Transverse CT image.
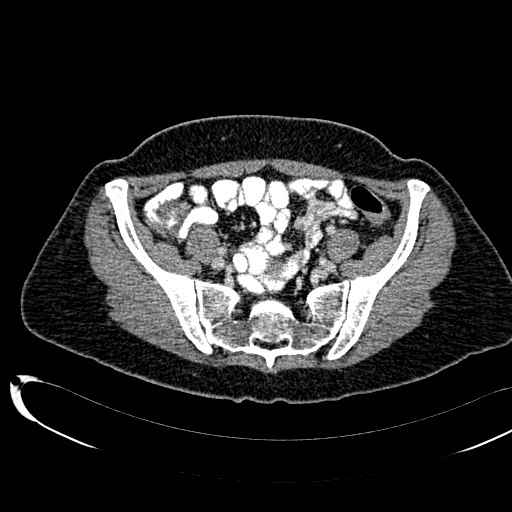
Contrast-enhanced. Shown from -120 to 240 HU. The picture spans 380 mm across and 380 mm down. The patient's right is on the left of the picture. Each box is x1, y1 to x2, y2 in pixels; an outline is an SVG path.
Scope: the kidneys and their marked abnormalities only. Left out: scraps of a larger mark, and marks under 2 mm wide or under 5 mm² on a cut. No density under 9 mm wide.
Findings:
The slice lies below the level of the kidneys, by about 8 cm; no kidney tissue is cut.